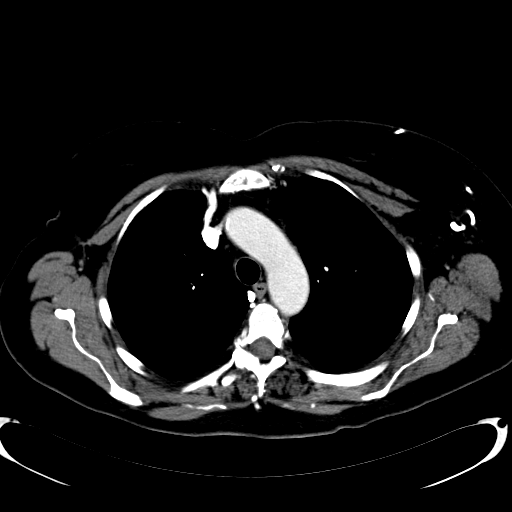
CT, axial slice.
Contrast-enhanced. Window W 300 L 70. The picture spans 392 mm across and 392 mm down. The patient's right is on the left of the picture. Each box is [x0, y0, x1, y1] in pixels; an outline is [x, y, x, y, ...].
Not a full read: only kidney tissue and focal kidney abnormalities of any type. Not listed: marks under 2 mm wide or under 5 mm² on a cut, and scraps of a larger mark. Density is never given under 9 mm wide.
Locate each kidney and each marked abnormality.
This slice is roughly 22 cm above the level of the kidneys and shows no kidney.